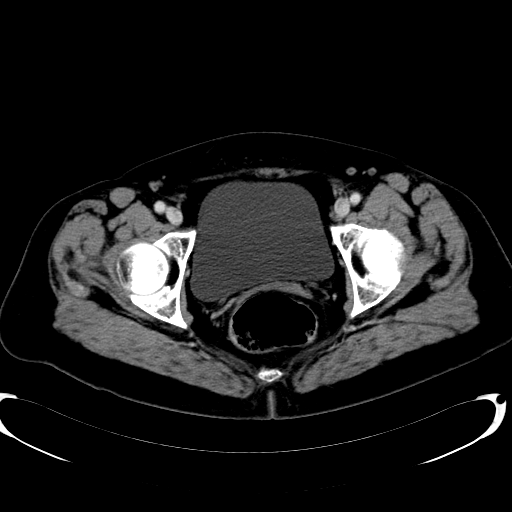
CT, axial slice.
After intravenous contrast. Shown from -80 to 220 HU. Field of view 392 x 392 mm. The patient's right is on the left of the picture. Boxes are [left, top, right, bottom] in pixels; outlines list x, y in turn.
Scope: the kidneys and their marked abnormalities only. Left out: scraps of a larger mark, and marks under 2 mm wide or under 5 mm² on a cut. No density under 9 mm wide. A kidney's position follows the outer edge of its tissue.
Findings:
The slice lies below the level of the kidneys, by about 15 cm; no kidney tissue is cut.